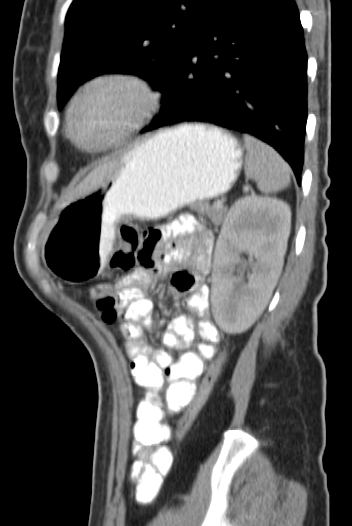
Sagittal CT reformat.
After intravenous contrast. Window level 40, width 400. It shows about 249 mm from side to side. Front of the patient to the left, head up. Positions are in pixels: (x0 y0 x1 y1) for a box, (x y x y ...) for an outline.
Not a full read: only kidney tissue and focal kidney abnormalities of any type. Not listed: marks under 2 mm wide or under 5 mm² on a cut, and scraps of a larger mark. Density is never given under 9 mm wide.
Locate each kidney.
Left kidney tissue: (209 195 294 337).
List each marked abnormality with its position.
No lesion is recorded in the left kidney on this cut.